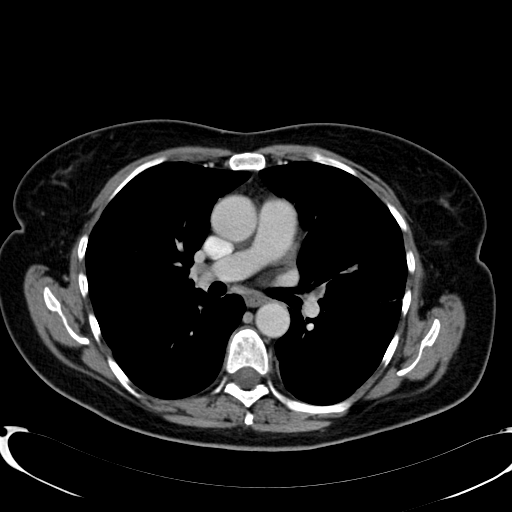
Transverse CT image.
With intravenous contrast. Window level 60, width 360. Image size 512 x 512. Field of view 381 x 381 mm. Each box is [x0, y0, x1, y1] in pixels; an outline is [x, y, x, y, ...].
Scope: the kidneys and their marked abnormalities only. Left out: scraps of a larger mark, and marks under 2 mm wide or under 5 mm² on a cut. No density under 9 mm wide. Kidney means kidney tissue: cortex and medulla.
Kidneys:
This slice is about 14 cm above the level of the kidneys and shows no kidney.